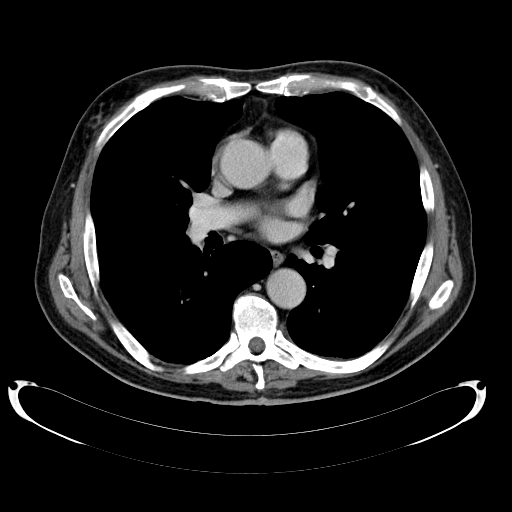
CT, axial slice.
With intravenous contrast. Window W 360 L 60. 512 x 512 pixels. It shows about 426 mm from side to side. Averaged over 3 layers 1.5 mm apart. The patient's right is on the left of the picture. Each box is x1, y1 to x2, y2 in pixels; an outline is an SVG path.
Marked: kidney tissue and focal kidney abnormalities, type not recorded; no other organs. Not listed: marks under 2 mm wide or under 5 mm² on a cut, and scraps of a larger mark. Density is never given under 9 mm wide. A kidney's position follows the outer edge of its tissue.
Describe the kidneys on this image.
This slice is about 12 cm above the level of the kidneys and shows no kidney.